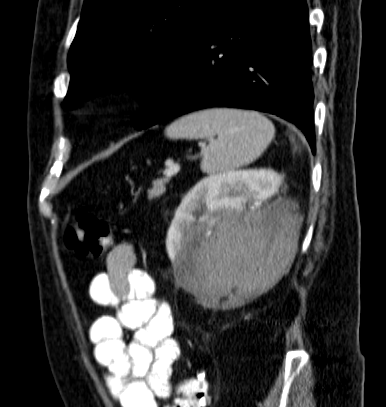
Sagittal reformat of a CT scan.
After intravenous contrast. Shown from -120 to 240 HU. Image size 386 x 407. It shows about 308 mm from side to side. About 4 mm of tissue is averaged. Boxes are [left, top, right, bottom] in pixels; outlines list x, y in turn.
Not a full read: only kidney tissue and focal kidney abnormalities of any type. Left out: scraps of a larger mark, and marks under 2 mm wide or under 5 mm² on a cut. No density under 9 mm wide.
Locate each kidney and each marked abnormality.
Left kidney tissue: outline [239, 169, 270, 169, 277, 173, 280, 173, 280, 175, 284, 177, 286, 184, 286, 191, 284, 193, 288, 197, 279, 199, 248, 199, 246, 201, 247, 203, 245, 204, 249, 205, 243, 209, 212, 212, 206, 219, 198, 223, 198, 227, 195, 229, 196, 231, 192, 231, 189, 234, 190, 236, 181, 242, 179, 247, 181, 253, 171, 260, 167, 249, 168, 230, 175, 213, 186, 194, 194, 185, 206, 178, 224, 172].
Focal lesion of the left kidney, 116 x 77 mm, outline [282, 197, 291, 197, 296, 201, 299, 213, 302, 216, 302, 224, 299, 228, 298, 233, 298, 246, 296, 255, 289, 269, 276, 285, 265, 290, 263, 293, 257, 295, 254, 298, 248, 299, 247, 302, 234, 308, 225, 309, 211, 308, 203, 304, 200, 304, 198, 302, 198, 298, 195, 295, 193, 295, 189, 291, 186, 291, 178, 287, 172, 261, 174, 257, 181, 252, 179, 249, 180, 242, 183, 239, 187, 238, 190, 235, 189, 233, 191, 231, 198, 230, 197, 229, 195, 229, 198, 226, 198, 222, 205, 219, 213, 211, 235, 210, 248, 206, 260, 205, 258, 203, 245, 204, 251, 202, 246, 199, 269, 200]; about 55 HU inside, darker than the nearby kidney tissue (about 105 HU).